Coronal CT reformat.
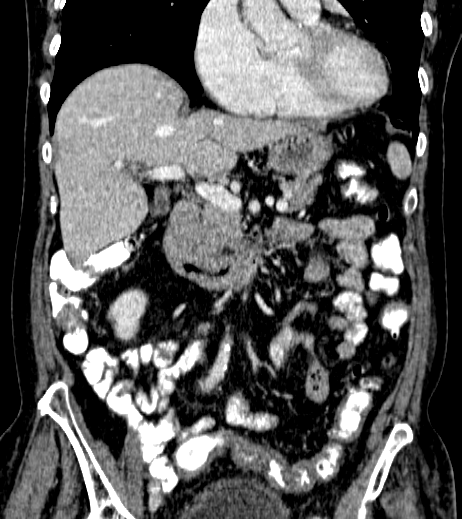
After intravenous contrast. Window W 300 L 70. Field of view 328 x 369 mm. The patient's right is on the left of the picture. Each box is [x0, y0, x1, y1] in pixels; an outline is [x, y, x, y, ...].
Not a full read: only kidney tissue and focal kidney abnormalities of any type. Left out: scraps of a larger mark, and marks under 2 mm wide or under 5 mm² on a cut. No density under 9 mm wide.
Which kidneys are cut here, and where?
Right kidney [107, 289, 147, 340]. The left kidney is not seen on this cut.
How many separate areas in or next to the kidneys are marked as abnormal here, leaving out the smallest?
None.
No focal abnormality is marked in the right kidney on this image.